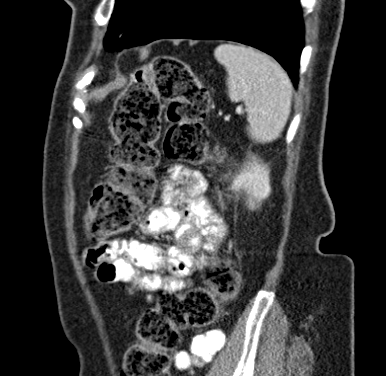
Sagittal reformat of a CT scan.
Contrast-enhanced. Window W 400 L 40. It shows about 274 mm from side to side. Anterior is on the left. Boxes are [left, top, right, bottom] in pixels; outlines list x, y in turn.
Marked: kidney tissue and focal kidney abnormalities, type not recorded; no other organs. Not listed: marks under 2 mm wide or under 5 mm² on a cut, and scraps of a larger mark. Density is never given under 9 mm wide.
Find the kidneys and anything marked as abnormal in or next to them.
Left kidney [229, 155, 273, 211].
No focal abnormality is marked in the left kidney on this image.